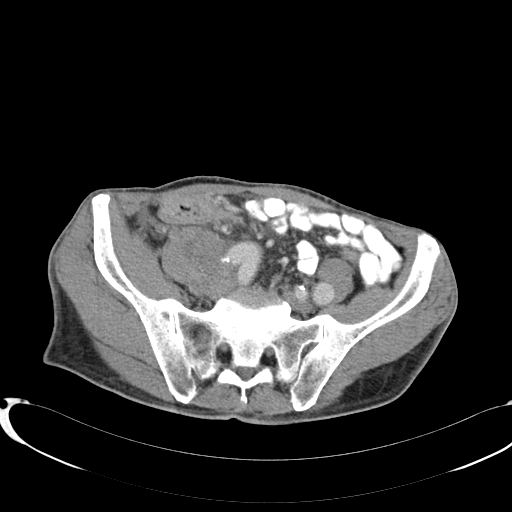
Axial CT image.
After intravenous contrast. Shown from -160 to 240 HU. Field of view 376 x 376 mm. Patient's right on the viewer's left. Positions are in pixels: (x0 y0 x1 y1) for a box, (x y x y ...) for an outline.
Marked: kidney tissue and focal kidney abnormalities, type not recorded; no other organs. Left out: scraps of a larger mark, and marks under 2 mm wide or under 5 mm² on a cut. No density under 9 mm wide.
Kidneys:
The slice lies below the level of the kidneys, by about 9 cm; no kidney tissue is cut.